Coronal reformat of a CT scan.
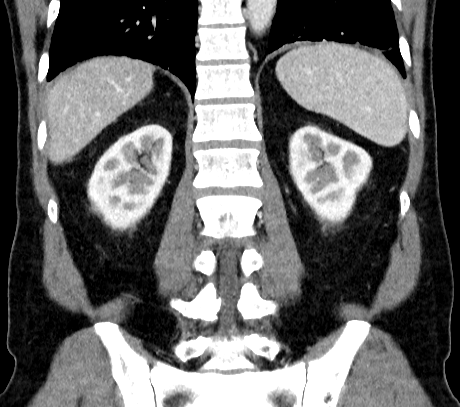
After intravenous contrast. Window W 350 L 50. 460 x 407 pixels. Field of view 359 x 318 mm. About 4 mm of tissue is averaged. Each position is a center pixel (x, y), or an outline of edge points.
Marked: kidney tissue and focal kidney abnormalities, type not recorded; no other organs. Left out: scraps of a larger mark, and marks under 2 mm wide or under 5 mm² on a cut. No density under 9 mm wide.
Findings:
Right kidney tissue: outline (151, 122) (155, 122) (164, 127) (172, 136) (172, 154) (170, 159) (168, 176) (160, 190) (158, 197) (149, 211) (132, 228) (126, 230) (114, 229) (106, 223) (103, 216) (96, 212) (93, 208) (91, 200) (88, 196) (88, 182) (95, 170) (97, 162) (109, 147) (112, 146) (121, 137) (134, 131) (138, 127) (142, 125) (147, 125). Left kidney tissue: outline (305, 125) (317, 126) (326, 132) (354, 143) (363, 148) (371, 158) (372, 166) (368, 180) (356, 194) (356, 199) (350, 213) (341, 223) (328, 224) (321, 220) (307, 203) (292, 177) (289, 168) (289, 144) (293, 134) (300, 127).
No focal abnormality is marked in either kidney on this image.